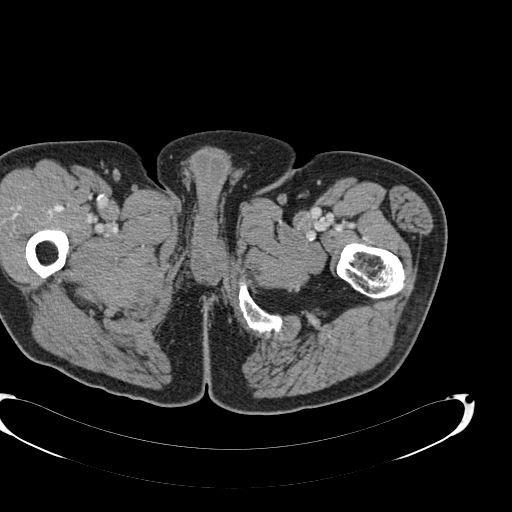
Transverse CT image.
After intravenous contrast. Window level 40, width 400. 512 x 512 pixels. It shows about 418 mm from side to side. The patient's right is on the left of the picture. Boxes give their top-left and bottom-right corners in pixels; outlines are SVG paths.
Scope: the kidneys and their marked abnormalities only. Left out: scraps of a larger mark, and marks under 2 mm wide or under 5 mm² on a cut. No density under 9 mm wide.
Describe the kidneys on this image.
This slice is about 22 cm below the level of the kidneys and shows no kidney.